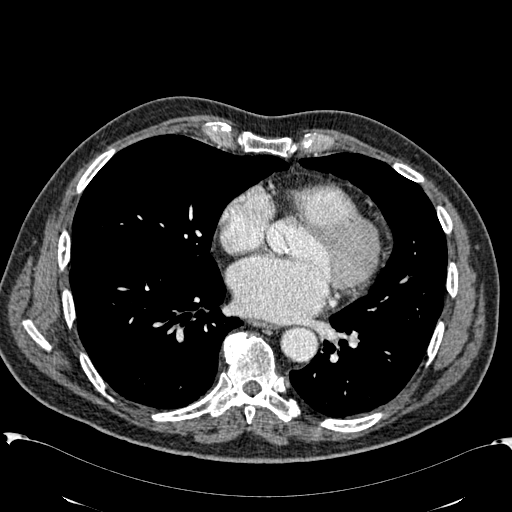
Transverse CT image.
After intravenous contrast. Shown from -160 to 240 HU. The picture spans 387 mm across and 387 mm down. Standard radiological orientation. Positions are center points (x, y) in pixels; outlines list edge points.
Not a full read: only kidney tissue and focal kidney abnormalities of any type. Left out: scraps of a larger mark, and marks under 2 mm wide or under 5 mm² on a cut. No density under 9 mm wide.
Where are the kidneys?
The slice lies above the level of the kidneys, by roughly 9 cm; no kidney tissue is cut.
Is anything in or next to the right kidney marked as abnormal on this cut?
No.
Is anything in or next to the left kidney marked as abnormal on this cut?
No.